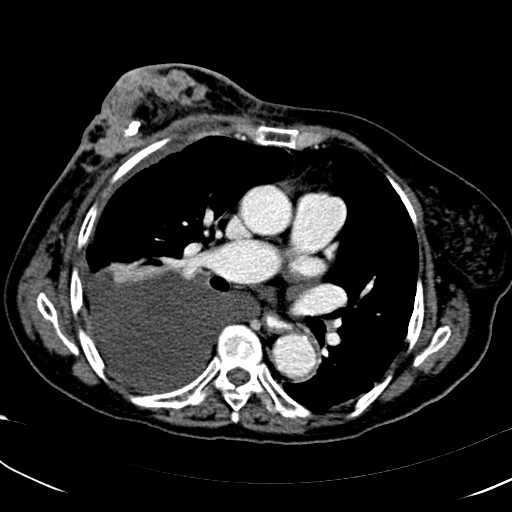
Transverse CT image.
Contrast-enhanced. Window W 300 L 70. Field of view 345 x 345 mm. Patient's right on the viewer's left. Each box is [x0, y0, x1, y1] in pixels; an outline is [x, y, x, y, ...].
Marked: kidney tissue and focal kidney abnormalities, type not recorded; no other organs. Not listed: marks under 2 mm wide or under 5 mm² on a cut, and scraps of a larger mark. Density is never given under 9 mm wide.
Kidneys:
The slice lies above the level of the kidney, by roughly 12 cm; no kidney tissue is cut.